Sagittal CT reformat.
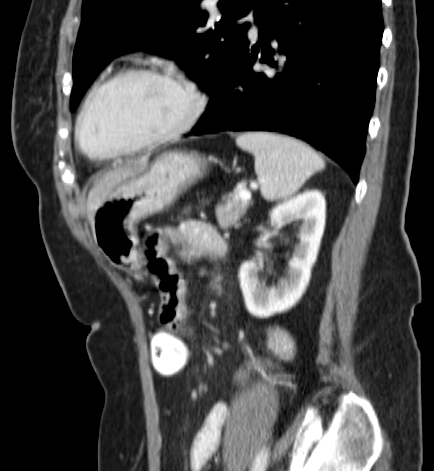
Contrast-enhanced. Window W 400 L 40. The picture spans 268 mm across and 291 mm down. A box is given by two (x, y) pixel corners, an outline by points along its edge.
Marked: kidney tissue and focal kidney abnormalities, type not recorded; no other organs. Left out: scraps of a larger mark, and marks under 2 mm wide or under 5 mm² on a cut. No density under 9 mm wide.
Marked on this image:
The left renal parenchyma is at (237, 188)-(328, 320).
No focal abnormality is recorded in the left kidney on this cut.